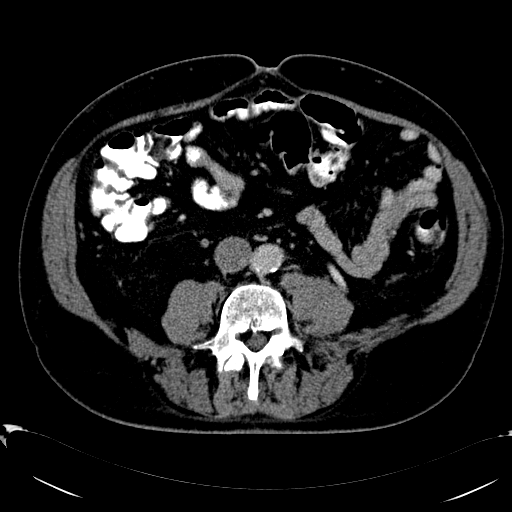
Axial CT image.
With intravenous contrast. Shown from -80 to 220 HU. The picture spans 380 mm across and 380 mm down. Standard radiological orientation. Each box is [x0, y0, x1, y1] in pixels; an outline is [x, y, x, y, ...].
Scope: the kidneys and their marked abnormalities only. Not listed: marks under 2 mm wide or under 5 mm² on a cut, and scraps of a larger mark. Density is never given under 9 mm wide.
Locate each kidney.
The slice lies below the level of the kidney, by less than 3 cm; no kidney tissue is cut.
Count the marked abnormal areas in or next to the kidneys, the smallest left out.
None.